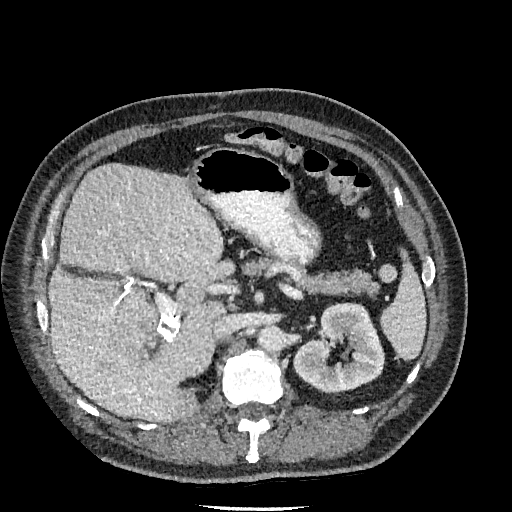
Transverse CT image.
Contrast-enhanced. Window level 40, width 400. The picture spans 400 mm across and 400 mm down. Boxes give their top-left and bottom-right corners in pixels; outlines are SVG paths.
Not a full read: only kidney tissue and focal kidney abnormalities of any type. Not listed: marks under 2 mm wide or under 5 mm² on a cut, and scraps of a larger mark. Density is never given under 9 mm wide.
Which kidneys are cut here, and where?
There is no right kidney. Left kidney tissue: outline M341 304L358 305L363 307L367 311L369 320L378 335L379 343L383 354V367L380 373L375 378L366 383L351 388L350 390L329 392L313 386L298 375L295 372L294 361L298 351L301 348L311 342H323L329 346L325 363L330 368L343 367L350 365L354 362V359L352 355L355 352V351L350 343L348 336L343 335L339 339L334 340L328 336L323 330L322 317L324 312L331 306Z.
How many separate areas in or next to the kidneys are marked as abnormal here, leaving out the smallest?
None.
The left kidney shows no marked lesion here.